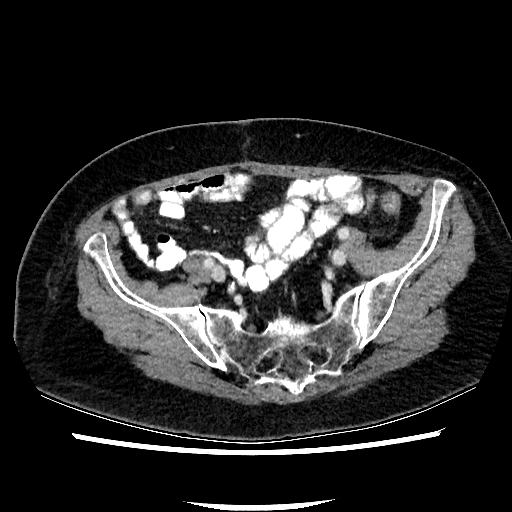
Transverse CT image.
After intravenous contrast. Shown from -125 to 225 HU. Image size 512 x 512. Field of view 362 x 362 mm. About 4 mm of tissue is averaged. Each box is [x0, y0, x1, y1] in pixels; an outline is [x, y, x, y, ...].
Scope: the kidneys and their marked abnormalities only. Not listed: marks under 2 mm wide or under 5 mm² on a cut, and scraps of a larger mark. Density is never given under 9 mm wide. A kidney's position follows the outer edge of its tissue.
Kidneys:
No kidney is on this slice, which lies roughly 8 cm below the level of the kidneys.